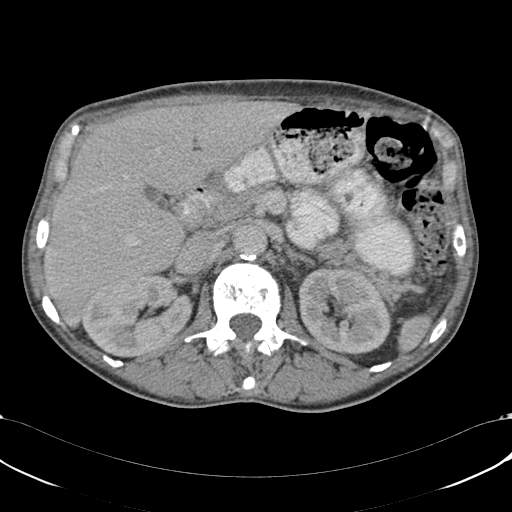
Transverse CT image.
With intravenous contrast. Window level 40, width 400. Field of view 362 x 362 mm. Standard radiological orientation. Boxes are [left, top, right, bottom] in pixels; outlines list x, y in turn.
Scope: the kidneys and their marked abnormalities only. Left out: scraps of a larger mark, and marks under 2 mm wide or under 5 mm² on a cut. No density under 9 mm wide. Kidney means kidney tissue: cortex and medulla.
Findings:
Right kidney [81, 274, 194, 359]. Left kidney tissue: [297, 267, 393, 356].
No lesion is recorded in the right kidney on this cut.